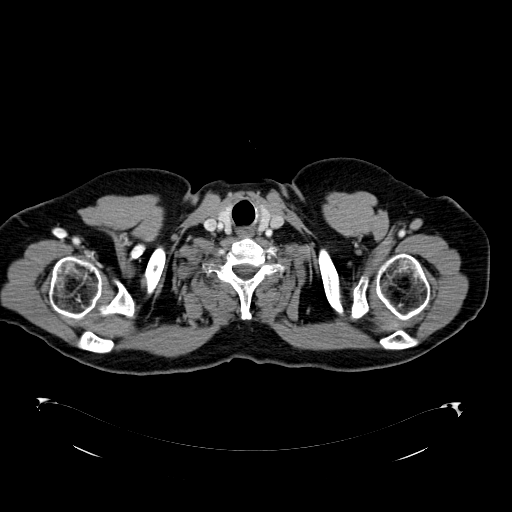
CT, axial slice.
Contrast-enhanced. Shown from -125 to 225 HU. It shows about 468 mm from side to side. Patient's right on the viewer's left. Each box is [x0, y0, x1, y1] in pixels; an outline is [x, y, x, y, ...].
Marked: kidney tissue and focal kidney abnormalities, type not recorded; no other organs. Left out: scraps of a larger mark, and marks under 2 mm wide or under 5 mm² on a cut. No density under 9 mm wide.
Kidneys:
No kidney is on this slice, which lies roughly 28 cm above the level of the kidneys.